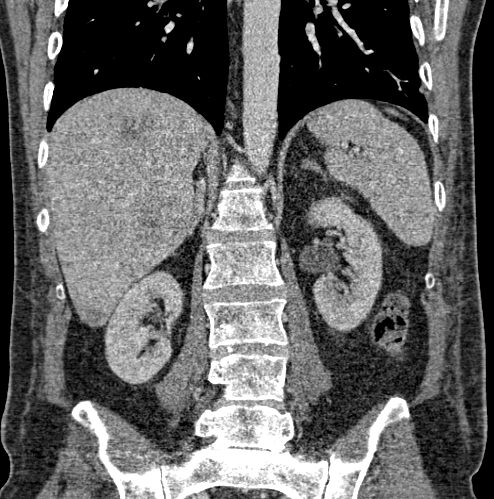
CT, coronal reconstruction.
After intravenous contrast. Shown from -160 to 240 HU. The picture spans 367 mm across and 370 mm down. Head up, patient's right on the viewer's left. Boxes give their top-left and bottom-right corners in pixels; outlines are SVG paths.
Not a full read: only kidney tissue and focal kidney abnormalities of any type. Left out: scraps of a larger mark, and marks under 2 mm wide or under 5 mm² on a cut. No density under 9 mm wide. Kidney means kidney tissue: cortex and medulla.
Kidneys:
Right kidney tissue: outline M154 274H166L170 276L180 288L182 293V300L177 317H172L170 307L159 298L156 299L149 306L146 321L142 324L145 326L146 342L141 350L140 354L142 356L146 355L148 349L159 338H165L168 341L171 347V353L166 362L151 379L142 383L131 384L124 382L112 370L107 362L105 351V335L107 325L128 292L144 278Z. Left kidney tissue: outline M326 198H335L340 200L345 208L351 214L354 216L362 217L371 225L380 241V247L383 255V265L381 269L378 295L370 308L369 314L360 324L350 331L338 330L324 319L320 312V309L317 306V300L314 294V287L316 282L320 280L322 277L330 274L336 275L343 285L348 286L351 284L349 280L352 275V273L350 270V265L347 261V257L349 255L347 252L348 240L344 228L341 226L321 227L320 224L309 221L310 210L315 208L316 204L319 201H322Z.
No focal abnormality is marked in the left kidney on this image.